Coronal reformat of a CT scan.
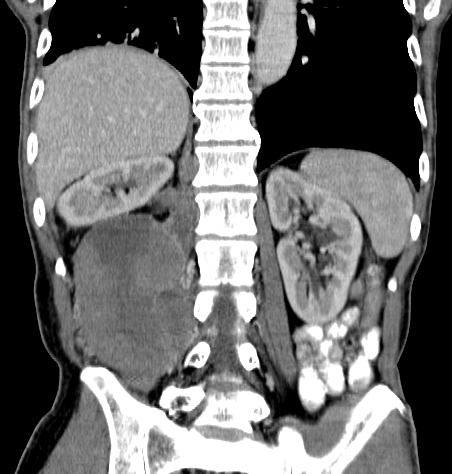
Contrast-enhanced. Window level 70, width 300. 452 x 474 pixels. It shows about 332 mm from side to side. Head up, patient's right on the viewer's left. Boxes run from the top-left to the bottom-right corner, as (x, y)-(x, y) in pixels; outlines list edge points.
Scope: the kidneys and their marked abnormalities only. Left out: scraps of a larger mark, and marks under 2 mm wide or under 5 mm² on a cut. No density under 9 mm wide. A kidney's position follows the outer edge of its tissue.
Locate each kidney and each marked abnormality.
Right kidney tissue: (57, 153)-(176, 228). The left renal parenchyma is at (264, 164)-(364, 325).
No focal abnormality is marked in either kidney on this image.